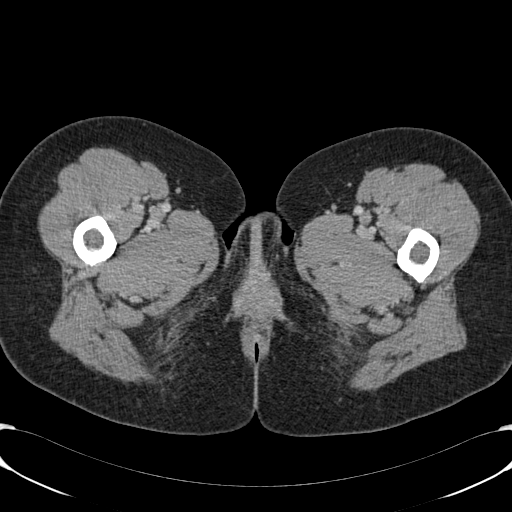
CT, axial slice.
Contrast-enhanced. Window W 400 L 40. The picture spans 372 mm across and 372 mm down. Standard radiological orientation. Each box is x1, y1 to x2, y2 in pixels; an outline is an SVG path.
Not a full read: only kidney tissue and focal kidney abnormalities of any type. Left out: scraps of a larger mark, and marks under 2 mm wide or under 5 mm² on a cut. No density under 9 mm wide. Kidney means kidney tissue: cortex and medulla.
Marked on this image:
No kidney is on this slice, which lies roughly 23 cm below the level of the kidneys.